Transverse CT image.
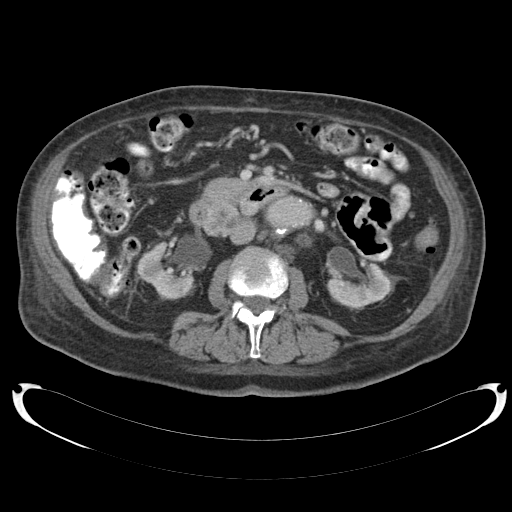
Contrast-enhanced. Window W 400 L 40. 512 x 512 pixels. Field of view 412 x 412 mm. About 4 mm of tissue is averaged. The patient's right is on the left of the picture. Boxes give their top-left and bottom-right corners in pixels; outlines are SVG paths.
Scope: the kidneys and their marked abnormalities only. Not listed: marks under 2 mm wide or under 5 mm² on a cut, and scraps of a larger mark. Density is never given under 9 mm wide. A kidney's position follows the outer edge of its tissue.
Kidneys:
Right kidney tissue: outline M160 244L166 245V252L162 259V264L168 270L178 275L192 274L199 287L194 295L178 300H167L157 295L154 290V287L146 281L142 275L140 279V276L138 274L139 261L149 250Z. Left kidney tissue: outline M364 262L379 266L391 282L392 291L382 301L371 303L363 308H350L337 302L328 291V281L331 278H336L358 286L362 285L363 283H367L370 279V275L363 267Z.